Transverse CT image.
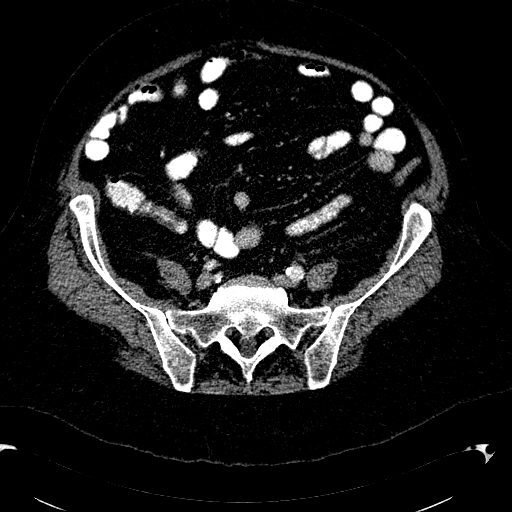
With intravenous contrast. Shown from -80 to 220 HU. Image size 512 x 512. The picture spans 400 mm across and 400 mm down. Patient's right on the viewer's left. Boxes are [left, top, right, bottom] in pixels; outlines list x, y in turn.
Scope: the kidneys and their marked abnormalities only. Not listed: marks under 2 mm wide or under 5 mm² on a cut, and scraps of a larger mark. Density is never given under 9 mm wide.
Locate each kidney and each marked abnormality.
The slice lies below the level of the kidneys, by roughly 6 cm; no kidney tissue is cut.